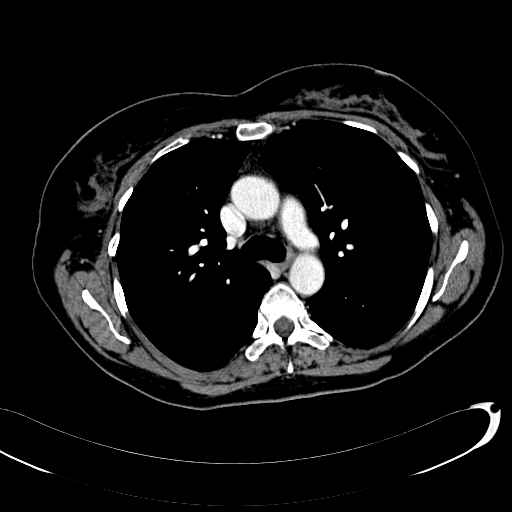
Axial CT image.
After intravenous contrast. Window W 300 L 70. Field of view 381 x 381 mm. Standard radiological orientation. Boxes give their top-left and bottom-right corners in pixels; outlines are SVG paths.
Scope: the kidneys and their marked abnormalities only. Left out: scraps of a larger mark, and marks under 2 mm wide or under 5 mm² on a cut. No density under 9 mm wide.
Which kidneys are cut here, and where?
No kidney is on this slice, which lies roughly 18 cm above the level of the kidneys.
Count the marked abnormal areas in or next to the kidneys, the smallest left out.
None.